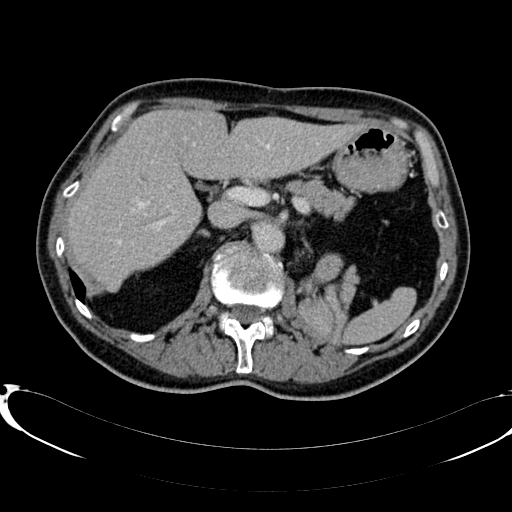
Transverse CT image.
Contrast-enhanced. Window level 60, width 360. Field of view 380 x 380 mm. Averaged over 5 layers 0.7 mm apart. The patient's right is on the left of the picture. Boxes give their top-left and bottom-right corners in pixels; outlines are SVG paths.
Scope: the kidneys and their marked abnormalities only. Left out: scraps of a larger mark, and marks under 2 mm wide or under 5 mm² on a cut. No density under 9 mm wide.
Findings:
This slice is less than 3 cm above the level of the kidney and shows no kidney.